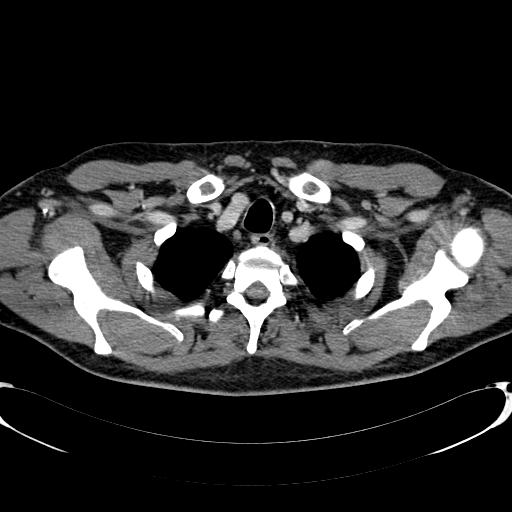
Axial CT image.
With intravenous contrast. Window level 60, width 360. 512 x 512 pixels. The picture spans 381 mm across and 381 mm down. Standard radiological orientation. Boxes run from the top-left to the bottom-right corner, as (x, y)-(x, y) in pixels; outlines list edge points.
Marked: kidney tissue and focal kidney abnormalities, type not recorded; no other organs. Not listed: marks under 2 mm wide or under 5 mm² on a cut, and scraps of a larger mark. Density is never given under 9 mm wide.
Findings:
No kidney is on this slice, which lies about 22 cm above the level of the kidneys.